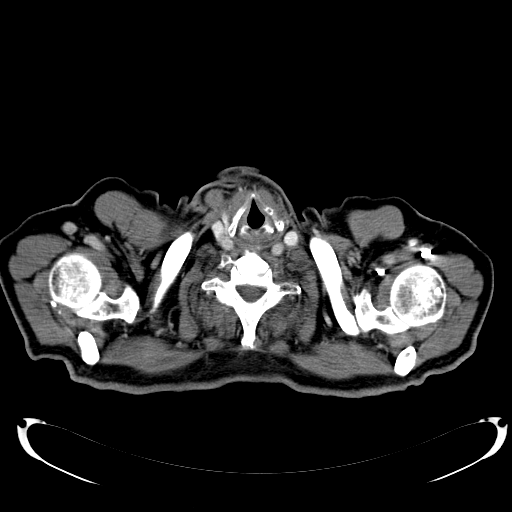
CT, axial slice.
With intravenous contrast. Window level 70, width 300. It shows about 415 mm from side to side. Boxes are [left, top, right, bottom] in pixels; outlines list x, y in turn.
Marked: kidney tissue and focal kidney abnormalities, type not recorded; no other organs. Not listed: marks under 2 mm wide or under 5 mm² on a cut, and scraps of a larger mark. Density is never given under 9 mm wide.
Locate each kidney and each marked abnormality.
This slice is roughly 32 cm above the level of the kidneys and shows no kidney.